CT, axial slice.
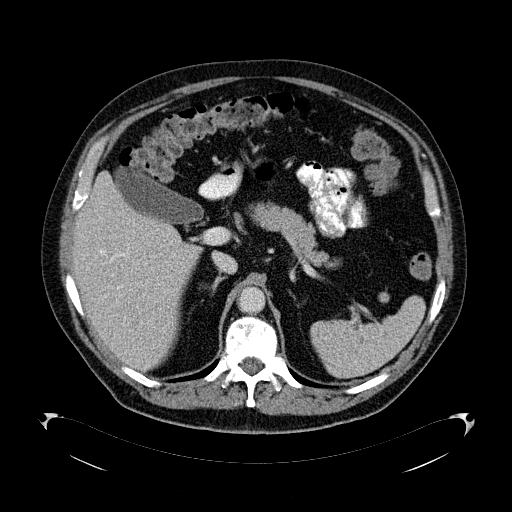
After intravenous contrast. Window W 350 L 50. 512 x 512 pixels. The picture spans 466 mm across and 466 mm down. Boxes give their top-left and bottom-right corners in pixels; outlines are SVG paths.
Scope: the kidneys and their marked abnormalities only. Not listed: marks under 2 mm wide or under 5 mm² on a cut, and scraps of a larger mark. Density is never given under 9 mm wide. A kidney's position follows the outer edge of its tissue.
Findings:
No kidney is on this slice, which lies roughly 3 cm above the level of the kidneys.